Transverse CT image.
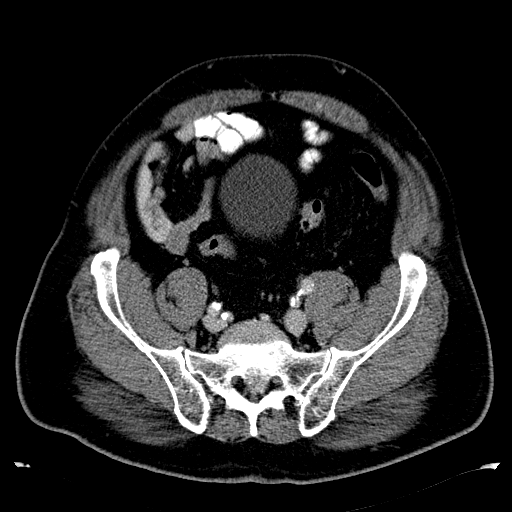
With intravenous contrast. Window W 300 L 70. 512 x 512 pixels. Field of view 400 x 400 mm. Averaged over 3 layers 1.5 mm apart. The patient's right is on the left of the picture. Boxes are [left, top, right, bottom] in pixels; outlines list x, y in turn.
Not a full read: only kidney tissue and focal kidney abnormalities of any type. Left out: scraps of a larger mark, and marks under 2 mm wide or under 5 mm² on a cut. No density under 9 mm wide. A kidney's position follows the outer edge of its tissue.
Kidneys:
The slice lies below the level of the kidneys, by about 8 cm; no kidney tissue is cut.